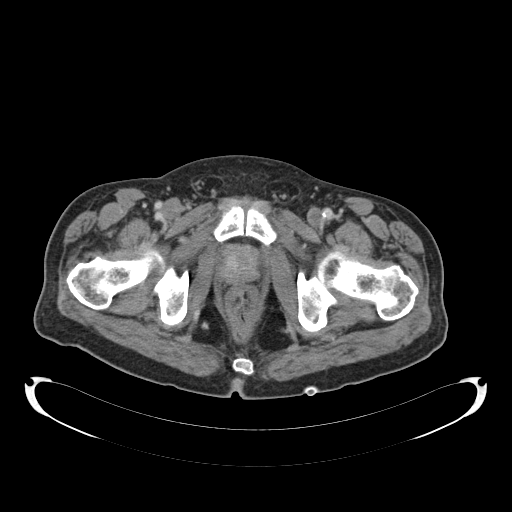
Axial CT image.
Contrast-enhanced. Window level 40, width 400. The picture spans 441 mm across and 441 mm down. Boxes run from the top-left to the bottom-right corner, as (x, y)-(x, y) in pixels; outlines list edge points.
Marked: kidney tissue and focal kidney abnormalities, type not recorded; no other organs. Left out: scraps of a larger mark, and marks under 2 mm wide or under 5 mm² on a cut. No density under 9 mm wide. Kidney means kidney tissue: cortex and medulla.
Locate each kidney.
This slice is roughly 14 cm below the level of the kidneys and shows no kidney.
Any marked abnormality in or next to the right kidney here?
No.
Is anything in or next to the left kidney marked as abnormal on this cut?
No.